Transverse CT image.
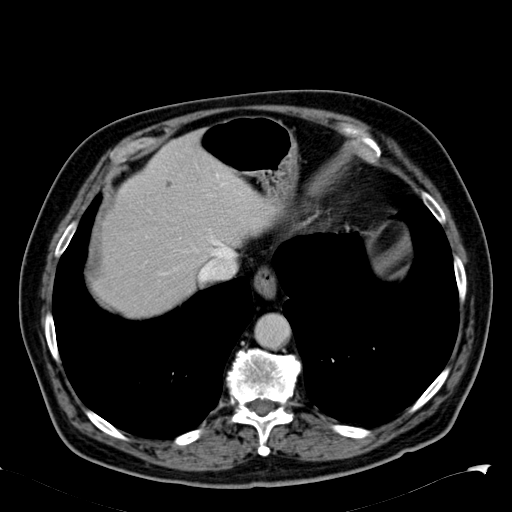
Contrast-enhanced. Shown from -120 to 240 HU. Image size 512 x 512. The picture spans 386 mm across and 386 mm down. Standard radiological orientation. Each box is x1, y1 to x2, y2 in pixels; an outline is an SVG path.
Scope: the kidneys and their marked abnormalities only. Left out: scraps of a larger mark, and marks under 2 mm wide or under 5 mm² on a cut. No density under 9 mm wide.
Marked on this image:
This slice is about 7 cm above the level of the kidney and shows no kidney.